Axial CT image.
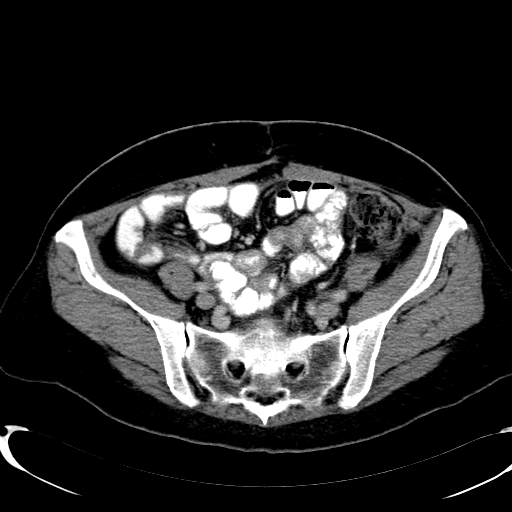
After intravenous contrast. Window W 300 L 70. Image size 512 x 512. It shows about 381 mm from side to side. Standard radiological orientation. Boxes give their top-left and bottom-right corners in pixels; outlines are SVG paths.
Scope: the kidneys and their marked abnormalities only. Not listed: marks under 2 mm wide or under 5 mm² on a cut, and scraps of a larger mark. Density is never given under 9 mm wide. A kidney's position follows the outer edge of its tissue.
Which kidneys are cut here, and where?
The slice lies below the level of the kidneys, by about 7 cm; no kidney tissue is cut.
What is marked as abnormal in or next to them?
None.